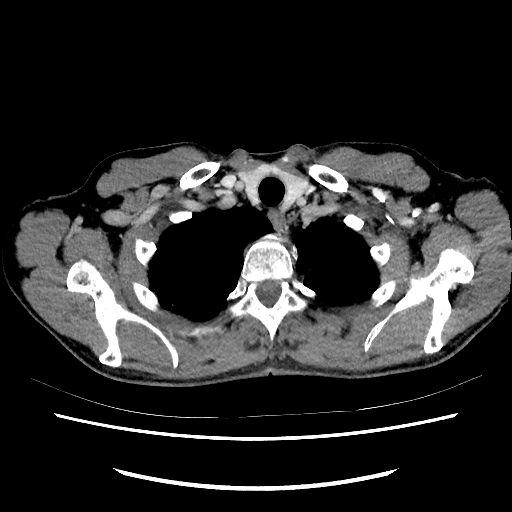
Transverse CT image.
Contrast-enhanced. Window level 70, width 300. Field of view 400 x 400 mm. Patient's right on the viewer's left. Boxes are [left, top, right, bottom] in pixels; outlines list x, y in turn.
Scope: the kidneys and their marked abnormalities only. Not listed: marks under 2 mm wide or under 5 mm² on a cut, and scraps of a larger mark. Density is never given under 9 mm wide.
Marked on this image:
The slice lies above the level of the kidneys, by about 25 cm; no kidney tissue is cut.